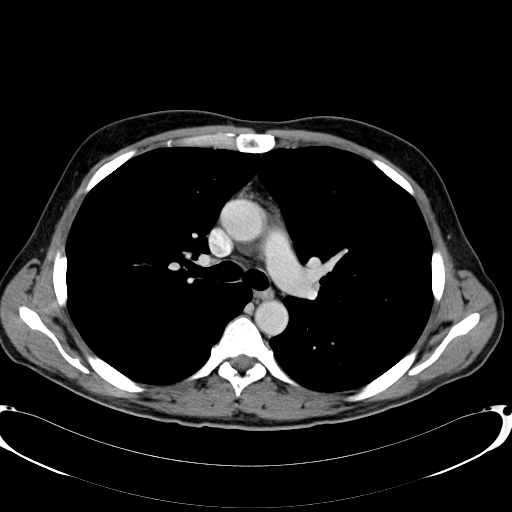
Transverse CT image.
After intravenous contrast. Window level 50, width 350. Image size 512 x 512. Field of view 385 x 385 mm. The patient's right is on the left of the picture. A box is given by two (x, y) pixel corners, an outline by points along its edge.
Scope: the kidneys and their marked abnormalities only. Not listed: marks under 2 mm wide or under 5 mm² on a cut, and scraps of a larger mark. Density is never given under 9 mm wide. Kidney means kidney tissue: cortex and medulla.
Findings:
The slice lies above the level of the kidneys, by about 19 cm; no kidney tissue is cut.